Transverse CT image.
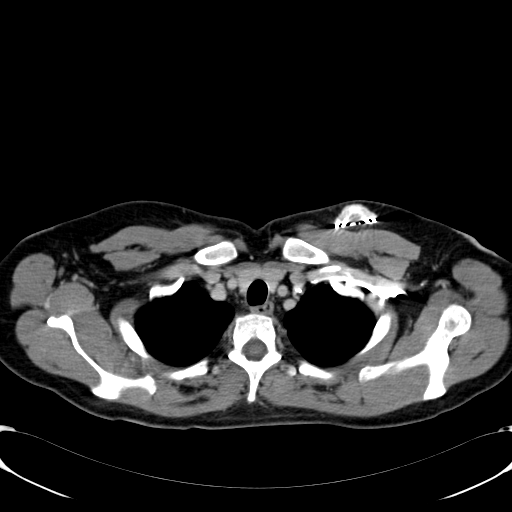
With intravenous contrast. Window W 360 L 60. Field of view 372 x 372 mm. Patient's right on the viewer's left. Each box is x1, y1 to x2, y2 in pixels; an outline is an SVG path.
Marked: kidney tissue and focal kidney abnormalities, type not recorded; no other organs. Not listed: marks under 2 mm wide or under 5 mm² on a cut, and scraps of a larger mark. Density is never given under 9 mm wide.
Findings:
No kidney is on this slice, which lies roughly 20 cm above the level of the kidneys.